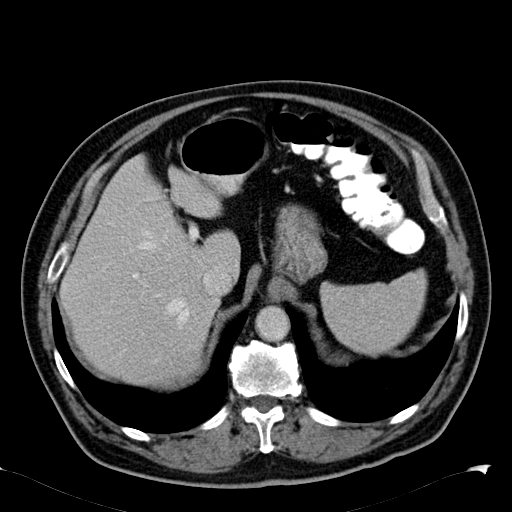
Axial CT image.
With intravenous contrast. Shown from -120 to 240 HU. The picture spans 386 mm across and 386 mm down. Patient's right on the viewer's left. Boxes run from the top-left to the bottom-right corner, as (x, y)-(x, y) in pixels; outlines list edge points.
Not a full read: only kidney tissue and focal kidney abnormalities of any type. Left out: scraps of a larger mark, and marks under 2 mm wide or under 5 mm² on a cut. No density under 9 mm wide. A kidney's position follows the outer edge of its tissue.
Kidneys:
The slice lies above the level of the kidney, by about 4 cm; no kidney tissue is cut.